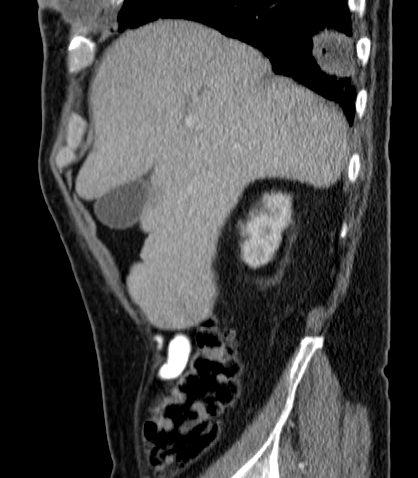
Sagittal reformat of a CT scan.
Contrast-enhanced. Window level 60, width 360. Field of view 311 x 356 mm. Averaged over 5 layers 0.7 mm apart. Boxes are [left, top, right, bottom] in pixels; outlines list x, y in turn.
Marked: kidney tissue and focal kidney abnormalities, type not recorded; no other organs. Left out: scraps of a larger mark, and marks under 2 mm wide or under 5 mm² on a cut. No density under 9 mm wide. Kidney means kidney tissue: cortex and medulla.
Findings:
Right kidney tissue: [239, 190, 295, 270].